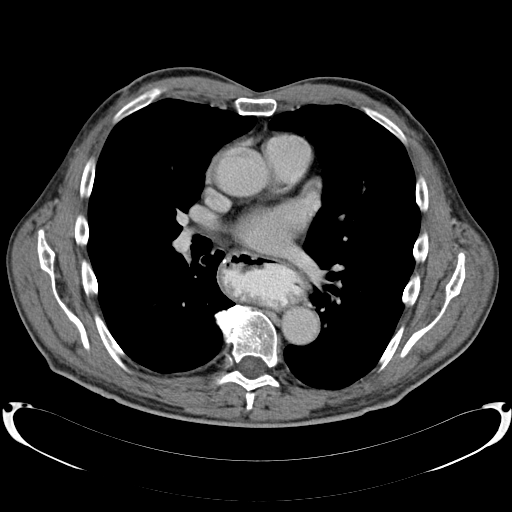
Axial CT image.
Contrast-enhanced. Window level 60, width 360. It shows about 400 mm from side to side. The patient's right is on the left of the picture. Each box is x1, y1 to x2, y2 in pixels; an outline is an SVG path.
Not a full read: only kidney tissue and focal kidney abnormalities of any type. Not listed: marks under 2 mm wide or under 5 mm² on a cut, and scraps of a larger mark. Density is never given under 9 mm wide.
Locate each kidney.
No kidney is on this slice, which lies about 8 cm above the level of the kidneys.
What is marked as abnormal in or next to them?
None.